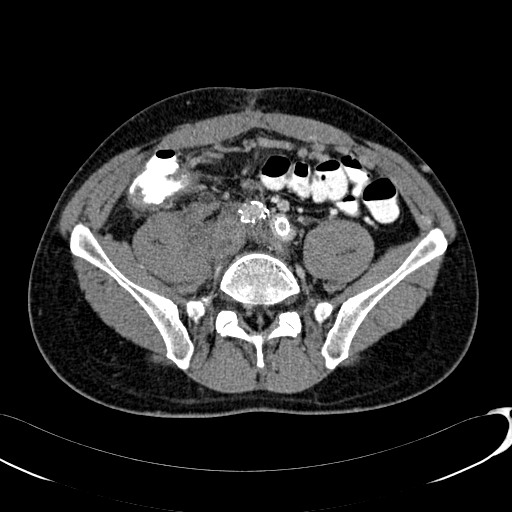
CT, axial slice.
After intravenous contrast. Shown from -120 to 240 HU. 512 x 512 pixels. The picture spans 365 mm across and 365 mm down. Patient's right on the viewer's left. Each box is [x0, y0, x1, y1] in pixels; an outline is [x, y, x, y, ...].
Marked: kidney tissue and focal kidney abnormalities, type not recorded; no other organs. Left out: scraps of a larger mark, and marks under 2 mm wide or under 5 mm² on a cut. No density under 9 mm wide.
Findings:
This slice is about 7 cm below the level of the kidneys and shows no kidney.